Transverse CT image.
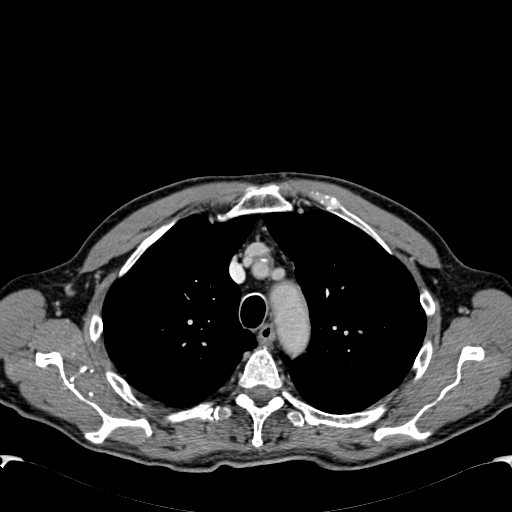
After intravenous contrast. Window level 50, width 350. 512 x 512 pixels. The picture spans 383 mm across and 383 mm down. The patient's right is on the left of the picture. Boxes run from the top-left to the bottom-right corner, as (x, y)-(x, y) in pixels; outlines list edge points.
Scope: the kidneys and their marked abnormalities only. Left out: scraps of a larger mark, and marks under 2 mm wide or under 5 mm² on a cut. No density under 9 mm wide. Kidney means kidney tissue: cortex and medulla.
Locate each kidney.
No kidney is on this slice, which lies roughly 19 cm above the level of the kidneys.
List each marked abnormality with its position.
None.